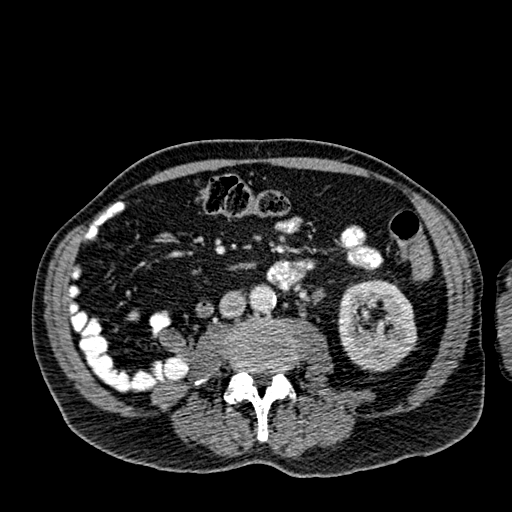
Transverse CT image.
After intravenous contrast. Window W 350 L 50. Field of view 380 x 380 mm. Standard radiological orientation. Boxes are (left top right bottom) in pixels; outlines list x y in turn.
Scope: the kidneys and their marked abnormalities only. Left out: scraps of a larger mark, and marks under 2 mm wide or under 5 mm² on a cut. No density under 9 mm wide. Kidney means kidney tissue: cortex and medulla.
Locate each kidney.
The right kidney is not seen on this cut. Left kidney (338 280 420 373).
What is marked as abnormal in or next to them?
The left kidney shows no marked lesion here.